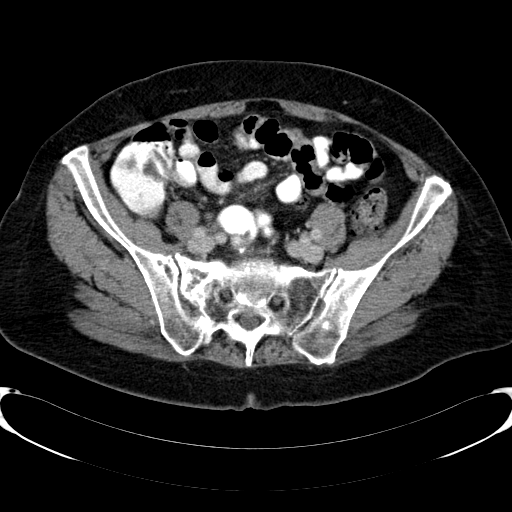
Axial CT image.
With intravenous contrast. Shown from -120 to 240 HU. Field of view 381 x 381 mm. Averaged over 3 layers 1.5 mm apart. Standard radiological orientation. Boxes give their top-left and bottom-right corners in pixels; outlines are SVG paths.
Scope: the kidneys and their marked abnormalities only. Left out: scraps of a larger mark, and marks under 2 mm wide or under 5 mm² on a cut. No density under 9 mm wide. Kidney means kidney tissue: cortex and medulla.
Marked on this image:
This slice is about 5 cm below the level of the kidneys and shows no kidney.